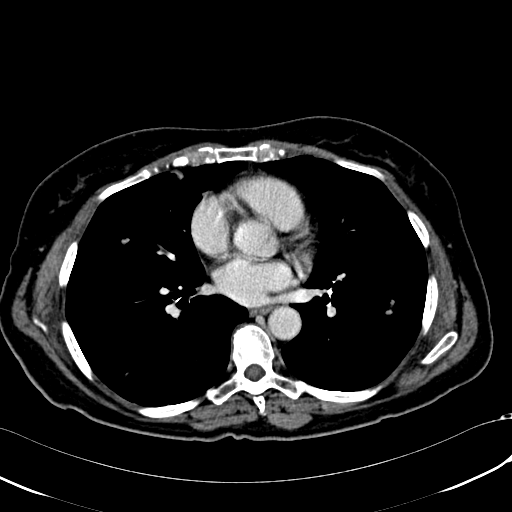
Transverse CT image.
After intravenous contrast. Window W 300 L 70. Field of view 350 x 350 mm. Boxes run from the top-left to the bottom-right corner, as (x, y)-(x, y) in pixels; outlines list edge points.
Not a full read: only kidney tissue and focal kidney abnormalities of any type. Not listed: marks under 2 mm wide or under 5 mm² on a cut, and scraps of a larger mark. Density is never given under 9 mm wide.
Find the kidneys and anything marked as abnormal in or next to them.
No kidney is on this slice, which lies roughly 12 cm above the level of the kidneys.